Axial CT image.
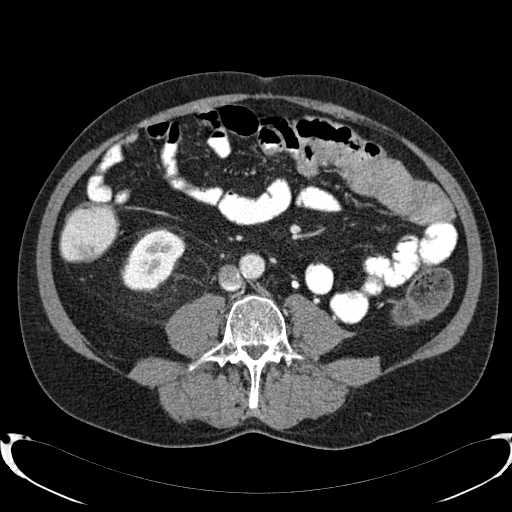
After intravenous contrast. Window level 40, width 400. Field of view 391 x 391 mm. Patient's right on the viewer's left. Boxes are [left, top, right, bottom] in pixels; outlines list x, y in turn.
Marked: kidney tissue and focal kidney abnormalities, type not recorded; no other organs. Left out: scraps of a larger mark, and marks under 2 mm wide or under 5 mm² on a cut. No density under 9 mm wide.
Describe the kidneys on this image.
The right renal parenchyma is at [121, 228, 187, 293]; the slice crosses its lower third. The left kidney is not seen on this cut.